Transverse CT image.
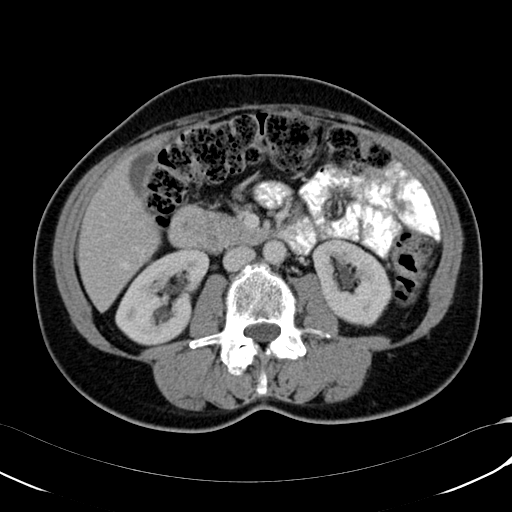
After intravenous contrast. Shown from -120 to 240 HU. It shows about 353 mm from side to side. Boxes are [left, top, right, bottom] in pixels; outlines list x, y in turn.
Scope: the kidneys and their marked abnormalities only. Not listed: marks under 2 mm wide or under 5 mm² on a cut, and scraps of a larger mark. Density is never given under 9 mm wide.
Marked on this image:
Right kidney tissue: outline [182, 250, 195, 250, 204, 253, 209, 260, 209, 267, 205, 275, 201, 279, 199, 286, 194, 290, 186, 289, 190, 282, 188, 277, 189, 272, 187, 270, 186, 269, 182, 271, 180, 274, 173, 274, 165, 286, 156, 293, 156, 294, 161, 299, 163, 297, 163, 294, 168, 293, 168, 303, 157, 310, 153, 317, 157, 324, 159, 324, 161, 322, 164, 323, 173, 315, 172, 303, 182, 293, 187, 293, 190, 298, 190, 316, 183, 329, 174, 337, 157, 344, 143, 344, 137, 342, 126, 334, 118, 325, 117, 326, 116, 313, 118, 308, 130, 286, 144, 270, 161, 258, 175, 252, 180, 252]. Left kidney tissue: outline [334, 239, 344, 240, 358, 246, 373, 257, 382, 266, 387, 275, 392, 288, 391, 298, 382, 315, 371, 325, 349, 323, 341, 319, 331, 309, 324, 296, 322, 281, 315, 267, 313, 254, 321, 246, 321, 244].
No focal abnormality is marked in either kidney on this image.